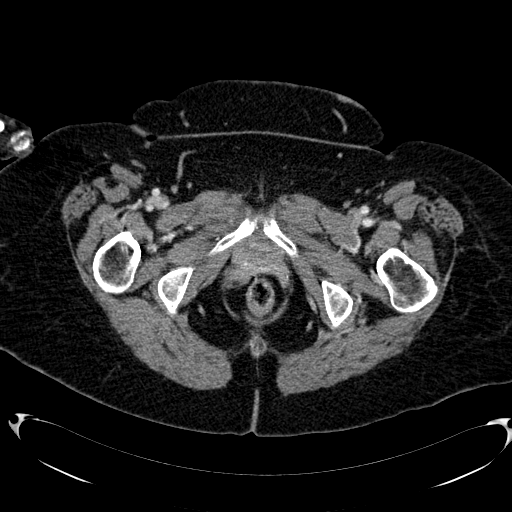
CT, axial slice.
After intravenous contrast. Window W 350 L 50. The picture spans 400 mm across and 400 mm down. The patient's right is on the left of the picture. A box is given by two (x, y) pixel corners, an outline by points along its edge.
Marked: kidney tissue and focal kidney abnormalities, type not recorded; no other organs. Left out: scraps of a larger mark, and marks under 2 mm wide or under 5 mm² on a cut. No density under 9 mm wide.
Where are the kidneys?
The slice lies below the level of the kidneys, by roughly 17 cm; no kidney tissue is cut.
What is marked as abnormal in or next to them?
None.